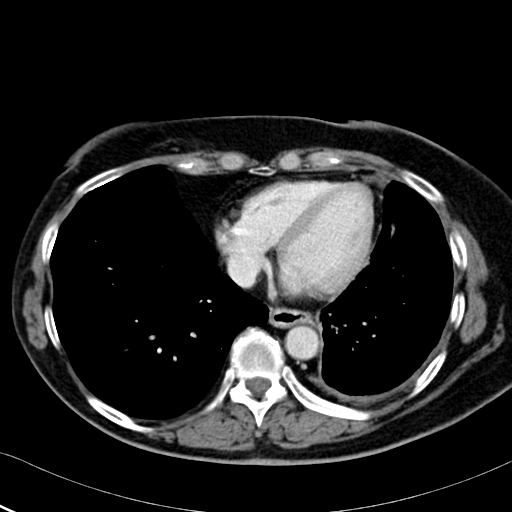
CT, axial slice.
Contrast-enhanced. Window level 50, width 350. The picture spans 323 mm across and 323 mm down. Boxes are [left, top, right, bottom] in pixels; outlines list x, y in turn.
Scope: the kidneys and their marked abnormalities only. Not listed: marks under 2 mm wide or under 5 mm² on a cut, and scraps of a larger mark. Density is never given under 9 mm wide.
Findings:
This slice is roughly 8 cm above the level of the kidneys and shows no kidney.